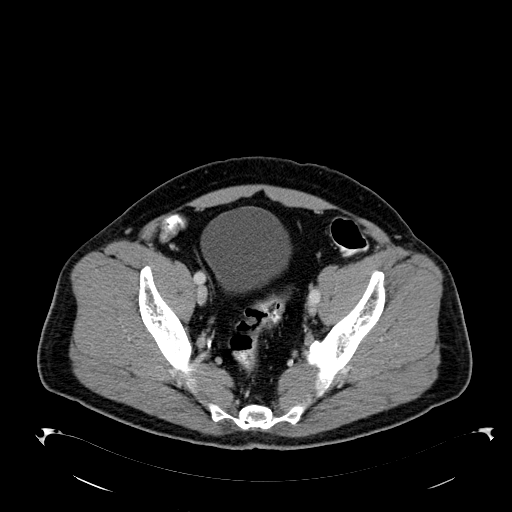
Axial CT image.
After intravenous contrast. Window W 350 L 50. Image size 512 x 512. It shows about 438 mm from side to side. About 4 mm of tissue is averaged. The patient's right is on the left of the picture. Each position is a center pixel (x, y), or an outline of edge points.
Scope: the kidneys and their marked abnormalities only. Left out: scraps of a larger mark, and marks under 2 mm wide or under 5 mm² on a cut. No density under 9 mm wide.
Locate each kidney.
No kidney is on this slice, which lies about 11 cm below the level of the kidneys.
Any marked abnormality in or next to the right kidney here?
No.
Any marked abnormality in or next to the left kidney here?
No.